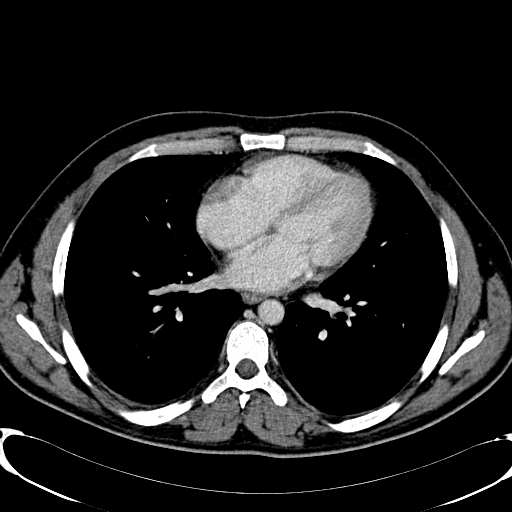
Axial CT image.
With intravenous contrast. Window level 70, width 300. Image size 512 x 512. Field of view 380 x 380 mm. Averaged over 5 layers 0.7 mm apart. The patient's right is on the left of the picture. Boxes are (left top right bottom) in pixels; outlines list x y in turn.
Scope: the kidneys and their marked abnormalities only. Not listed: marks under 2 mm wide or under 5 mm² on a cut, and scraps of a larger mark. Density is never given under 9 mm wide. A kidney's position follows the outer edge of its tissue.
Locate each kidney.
No kidney is on this slice, which lies about 10 cm above the level of the kidneys.
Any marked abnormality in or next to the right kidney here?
No.
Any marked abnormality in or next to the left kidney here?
No.